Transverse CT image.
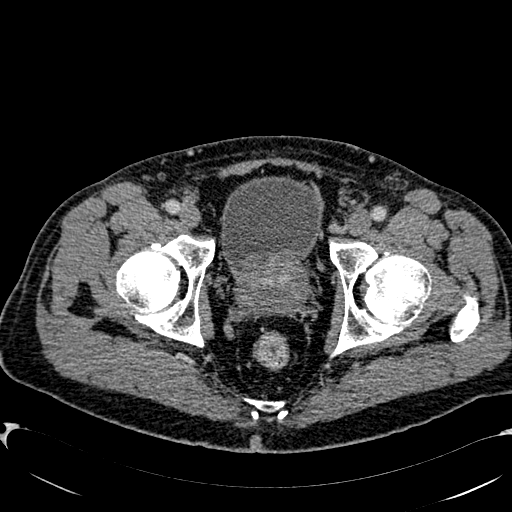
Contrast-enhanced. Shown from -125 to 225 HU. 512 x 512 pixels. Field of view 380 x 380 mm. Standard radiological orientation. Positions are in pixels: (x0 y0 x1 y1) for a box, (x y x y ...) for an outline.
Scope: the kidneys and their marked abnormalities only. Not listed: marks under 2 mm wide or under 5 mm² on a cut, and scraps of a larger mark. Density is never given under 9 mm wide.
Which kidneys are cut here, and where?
This slice is about 18 cm below the level of the kidney and shows no kidney.
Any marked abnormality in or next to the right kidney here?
No.
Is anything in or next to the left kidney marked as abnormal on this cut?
No.